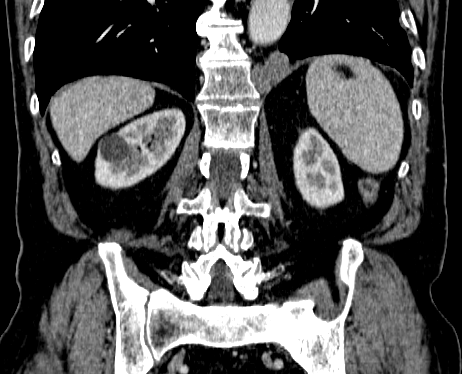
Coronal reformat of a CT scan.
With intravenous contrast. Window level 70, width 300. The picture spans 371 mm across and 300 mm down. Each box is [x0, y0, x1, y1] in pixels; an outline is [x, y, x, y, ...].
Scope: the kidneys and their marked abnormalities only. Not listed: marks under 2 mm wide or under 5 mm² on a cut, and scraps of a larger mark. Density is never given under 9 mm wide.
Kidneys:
Right kidney tissue: outline [170, 108, 178, 108, 183, 112, 183, 117, 186, 124, 181, 140, 168, 161, 156, 172, 131, 187, 120, 187, 118, 189, 113, 189, 111, 187, 104, 187, 99, 183, 96, 183, 95, 161, 97, 149, 100, 149, 102, 156, 106, 160, 113, 162, 115, 164, 120, 164, 130, 154, 130, 149, 128, 145, 118, 135, 120, 129, 122, 129, 132, 121, 141, 118, 147, 114, 152, 114, 154, 112, 159, 112, 161, 110, 168, 110]. Left kidney tissue: outline [309, 127, 314, 127, 317, 129, 329, 144, 338, 159, 342, 174, 342, 184, 344, 193, 342, 201, 327, 209, 318, 209, 318, 206, 313, 206, 305, 200, 297, 188, 295, 175, 293, 172, 295, 146, 300, 135].
Abnormality of the right kidney, lateral part, 26 mm, outline [113, 133, 116, 133, 121, 138, 123, 138, 127, 142, 130, 148, 129, 157, 124, 161, 125, 162, 121, 164, 114, 164, 106, 161, 102, 157, 101, 152, 98, 148, 99, 142, 104, 136, 110, 135]; average density 10 HU, near water density.
The left kidney shows no marked abnormality here.